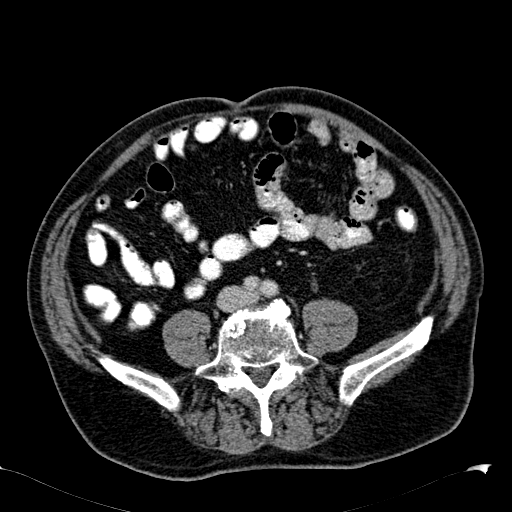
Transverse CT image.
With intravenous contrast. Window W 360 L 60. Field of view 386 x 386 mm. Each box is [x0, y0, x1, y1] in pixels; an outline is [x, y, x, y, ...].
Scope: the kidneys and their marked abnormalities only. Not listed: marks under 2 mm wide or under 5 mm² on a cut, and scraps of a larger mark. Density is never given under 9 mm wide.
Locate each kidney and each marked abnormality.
The slice lies below the level of the kidney, by less than 3 cm; no kidney tissue is cut.